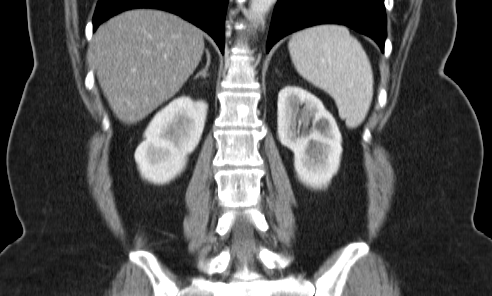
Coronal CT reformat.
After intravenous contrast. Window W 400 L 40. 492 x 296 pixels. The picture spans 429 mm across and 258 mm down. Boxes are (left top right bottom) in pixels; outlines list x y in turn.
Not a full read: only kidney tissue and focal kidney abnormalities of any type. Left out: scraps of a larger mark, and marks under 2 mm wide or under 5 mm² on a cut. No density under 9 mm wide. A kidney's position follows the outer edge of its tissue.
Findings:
Right kidney (133 94 209 186). Left kidney (275 82 344 191).
The left kidney has a focal abnormality of 15 x 11 mm, upper pole, at (287 93 302 113); average density 65 HU, lower than the kidney tissue beside it (about 140 HU).
14 x 13 mm focal abnormality of the left kidney, lateral part, at (313 117 332 135); attenuation near 25 HU, lower than the kidney tissue beside it (about 150 HU).